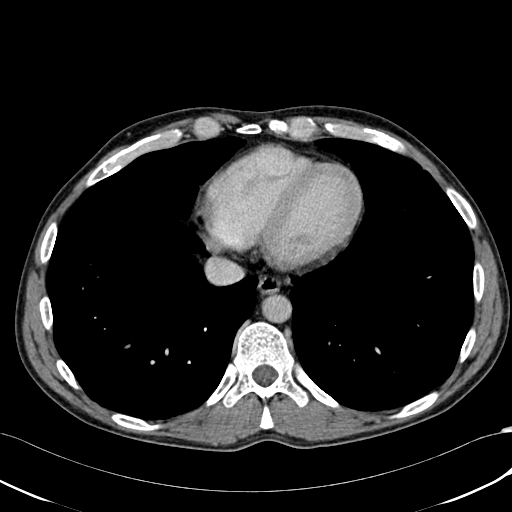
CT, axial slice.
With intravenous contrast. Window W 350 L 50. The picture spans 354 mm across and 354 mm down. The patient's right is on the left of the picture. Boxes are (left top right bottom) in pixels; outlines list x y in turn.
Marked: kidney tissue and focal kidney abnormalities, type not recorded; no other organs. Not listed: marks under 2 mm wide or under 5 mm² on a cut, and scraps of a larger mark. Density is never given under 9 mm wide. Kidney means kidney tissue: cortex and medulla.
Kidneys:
No kidney is on this slice, which lies about 7 cm above the level of the kidneys.